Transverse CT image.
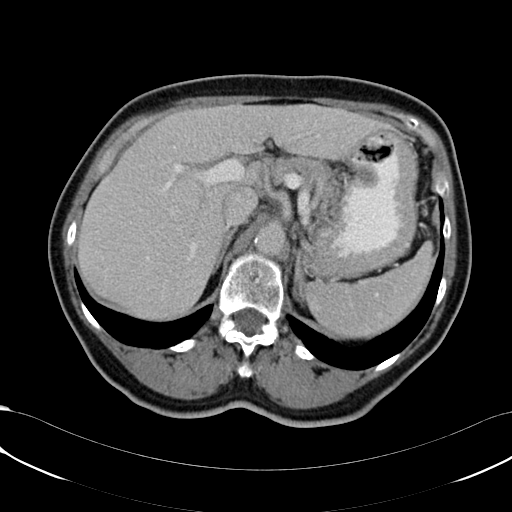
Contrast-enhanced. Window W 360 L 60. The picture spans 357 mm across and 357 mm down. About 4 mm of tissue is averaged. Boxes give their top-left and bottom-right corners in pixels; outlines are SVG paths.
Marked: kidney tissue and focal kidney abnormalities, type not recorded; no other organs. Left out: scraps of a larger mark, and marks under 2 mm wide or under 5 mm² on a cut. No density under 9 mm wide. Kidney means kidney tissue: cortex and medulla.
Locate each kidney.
This slice is less than 3 cm above the level of the kidneys and shows no kidney.
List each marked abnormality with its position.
None.